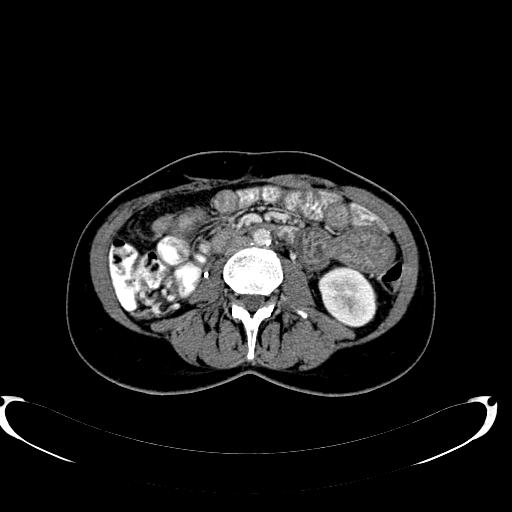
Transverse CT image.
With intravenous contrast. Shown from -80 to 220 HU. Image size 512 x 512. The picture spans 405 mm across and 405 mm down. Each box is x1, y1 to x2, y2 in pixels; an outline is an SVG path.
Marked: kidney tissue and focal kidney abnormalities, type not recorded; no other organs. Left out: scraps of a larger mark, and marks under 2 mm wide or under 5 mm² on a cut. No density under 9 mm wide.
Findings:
The right kidney is not seen on this cut. The left renal parenchyma is at x1=318 y1=267 x2=377 y2=328, at the level of its lower third.
The left kidney shows no marked abnormality here.